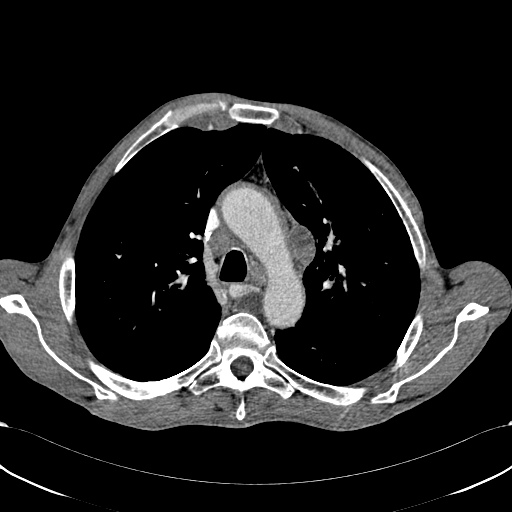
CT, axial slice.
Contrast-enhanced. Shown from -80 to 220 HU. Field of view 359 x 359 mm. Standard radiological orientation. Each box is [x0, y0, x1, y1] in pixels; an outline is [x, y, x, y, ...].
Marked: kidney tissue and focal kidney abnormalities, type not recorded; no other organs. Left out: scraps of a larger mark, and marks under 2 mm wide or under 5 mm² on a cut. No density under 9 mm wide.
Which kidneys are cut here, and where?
No kidney is on this slice, which lies about 22 cm above the level of the kidney.
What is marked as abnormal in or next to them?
None.